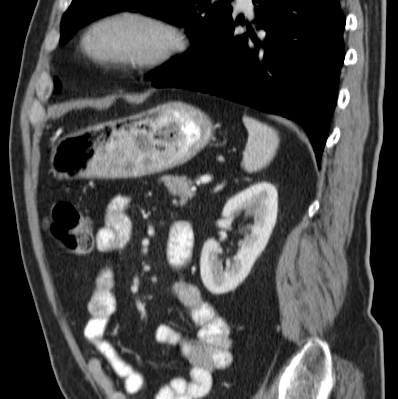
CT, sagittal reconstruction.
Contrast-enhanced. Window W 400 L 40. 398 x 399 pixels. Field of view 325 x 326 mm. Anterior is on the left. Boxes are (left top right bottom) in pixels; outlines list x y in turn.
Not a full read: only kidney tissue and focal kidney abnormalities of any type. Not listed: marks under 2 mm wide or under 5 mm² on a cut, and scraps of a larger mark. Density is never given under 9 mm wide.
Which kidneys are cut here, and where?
Left kidney tissue: outline (261 181 274 184 277 190 278 198 276 222 272 229 269 240 264 250 256 259 252 269 242 283 234 290 226 294 211 294 205 287 201 279 200 273 200 258 204 243 208 239 215 239 219 243 219 258 222 263 222 266 224 268 226 268 232 264 233 257 238 252 243 239 250 232 254 222 254 216 252 213 247 213 243 210 230 218 224 218 222 216 223 208 226 205 228 199 251 185).
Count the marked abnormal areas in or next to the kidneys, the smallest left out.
None.
No focal abnormality is marked in the left kidney on this image.